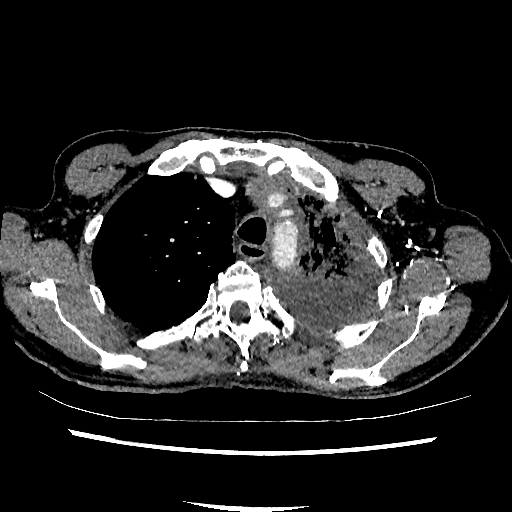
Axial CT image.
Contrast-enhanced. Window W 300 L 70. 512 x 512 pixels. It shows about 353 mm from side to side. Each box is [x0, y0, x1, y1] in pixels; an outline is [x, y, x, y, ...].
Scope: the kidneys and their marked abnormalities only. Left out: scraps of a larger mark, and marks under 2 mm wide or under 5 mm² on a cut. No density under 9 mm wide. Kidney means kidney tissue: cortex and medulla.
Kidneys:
The slice lies above the level of the kidneys, by roughly 19 cm; no kidney tissue is cut.